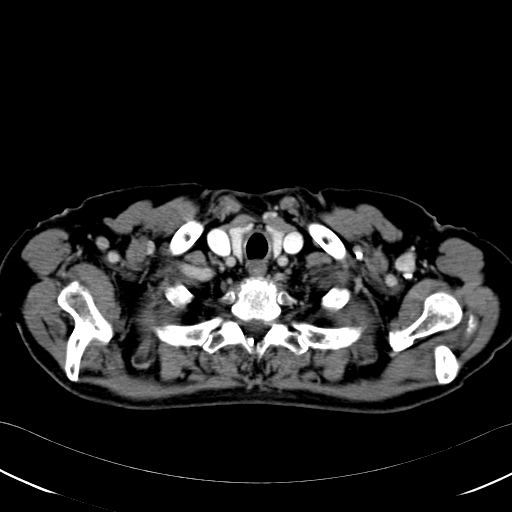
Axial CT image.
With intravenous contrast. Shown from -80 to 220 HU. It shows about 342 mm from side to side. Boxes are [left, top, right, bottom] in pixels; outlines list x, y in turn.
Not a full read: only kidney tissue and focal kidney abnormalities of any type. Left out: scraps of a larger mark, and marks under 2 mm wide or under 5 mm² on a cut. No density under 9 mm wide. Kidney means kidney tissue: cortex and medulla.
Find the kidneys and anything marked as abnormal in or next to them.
No kidney is on this slice, which lies about 26 cm above the level of the kidneys.